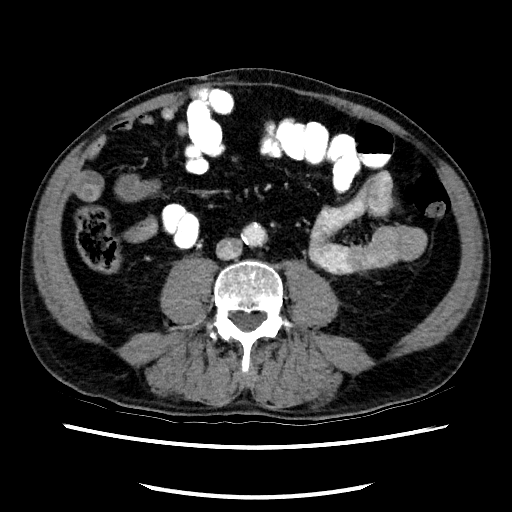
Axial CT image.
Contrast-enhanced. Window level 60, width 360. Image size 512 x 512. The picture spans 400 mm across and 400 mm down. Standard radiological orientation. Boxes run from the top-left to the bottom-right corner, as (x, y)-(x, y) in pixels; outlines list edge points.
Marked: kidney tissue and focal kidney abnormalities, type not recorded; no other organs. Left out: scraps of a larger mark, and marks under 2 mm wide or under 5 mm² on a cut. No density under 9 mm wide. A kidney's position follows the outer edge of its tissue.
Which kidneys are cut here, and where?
This slice is less than 3 cm below the level of the kidneys and shows no kidney.
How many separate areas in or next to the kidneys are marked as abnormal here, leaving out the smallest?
None.